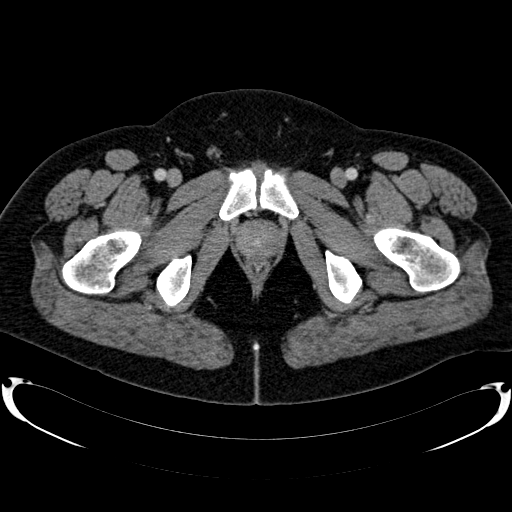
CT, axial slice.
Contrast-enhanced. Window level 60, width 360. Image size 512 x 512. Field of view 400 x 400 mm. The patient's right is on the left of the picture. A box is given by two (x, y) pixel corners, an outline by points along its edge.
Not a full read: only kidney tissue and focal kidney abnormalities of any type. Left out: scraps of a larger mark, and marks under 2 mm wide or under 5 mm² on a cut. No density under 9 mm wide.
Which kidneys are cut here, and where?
The slice lies below the level of the kidneys, by about 22 cm; no kidney tissue is cut.
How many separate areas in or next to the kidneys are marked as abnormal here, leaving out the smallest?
None.